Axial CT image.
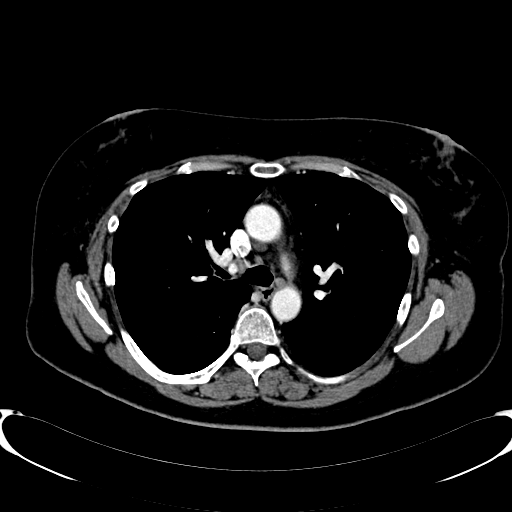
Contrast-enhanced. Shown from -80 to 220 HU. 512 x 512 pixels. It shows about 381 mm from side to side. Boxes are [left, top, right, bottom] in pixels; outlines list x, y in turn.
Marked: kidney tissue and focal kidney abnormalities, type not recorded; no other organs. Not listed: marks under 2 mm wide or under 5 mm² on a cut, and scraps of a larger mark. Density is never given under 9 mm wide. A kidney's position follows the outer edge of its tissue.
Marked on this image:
No kidney is on this slice, which lies roughly 18 cm above the level of the kidneys.